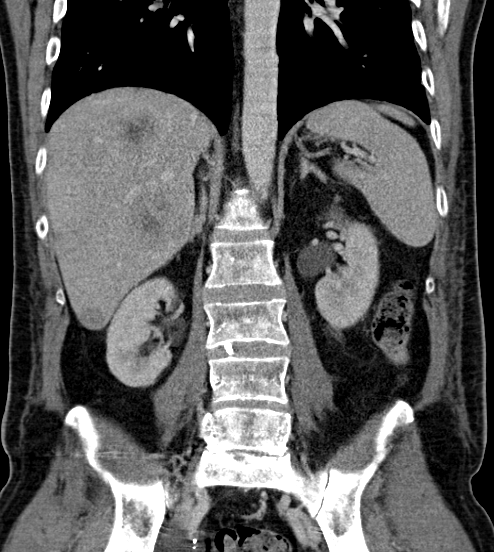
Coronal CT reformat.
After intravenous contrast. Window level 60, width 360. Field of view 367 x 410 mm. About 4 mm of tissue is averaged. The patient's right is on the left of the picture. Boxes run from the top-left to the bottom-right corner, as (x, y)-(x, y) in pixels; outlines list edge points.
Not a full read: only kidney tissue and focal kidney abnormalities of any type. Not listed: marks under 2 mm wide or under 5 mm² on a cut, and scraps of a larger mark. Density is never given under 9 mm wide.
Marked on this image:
The right renal parenchyma is at (105, 277)-(179, 389). Left kidney (314, 221)-(382, 329).
The left kidney shows no marked lesion here.